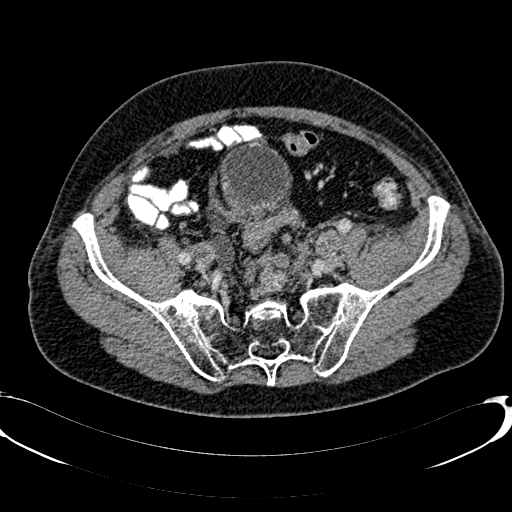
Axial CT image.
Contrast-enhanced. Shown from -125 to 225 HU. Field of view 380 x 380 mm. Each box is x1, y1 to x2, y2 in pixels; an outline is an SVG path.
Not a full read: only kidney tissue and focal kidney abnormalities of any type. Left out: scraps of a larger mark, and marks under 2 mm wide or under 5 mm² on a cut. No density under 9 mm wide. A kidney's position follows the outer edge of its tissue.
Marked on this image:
This slice is roughly 9 cm below the level of the kidneys and shows no kidney.